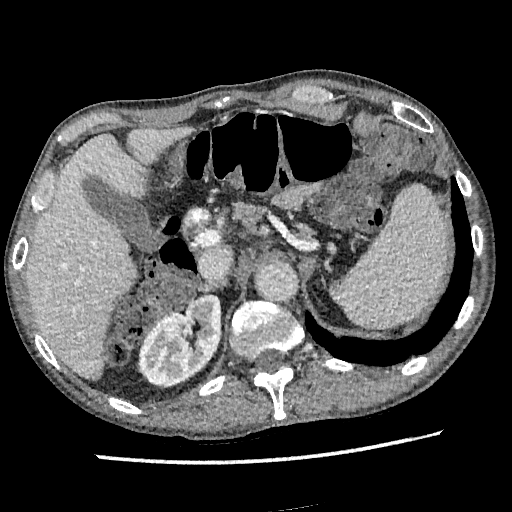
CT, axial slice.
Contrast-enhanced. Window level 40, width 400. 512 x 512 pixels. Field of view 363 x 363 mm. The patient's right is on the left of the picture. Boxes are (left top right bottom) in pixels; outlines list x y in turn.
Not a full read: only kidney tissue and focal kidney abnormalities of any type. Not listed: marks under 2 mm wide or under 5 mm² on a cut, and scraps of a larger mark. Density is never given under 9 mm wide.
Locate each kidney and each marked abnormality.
Right kidney tissue: (138 293 223 387). No left kidney on this image.
The right kidney shows no marked lesion here.